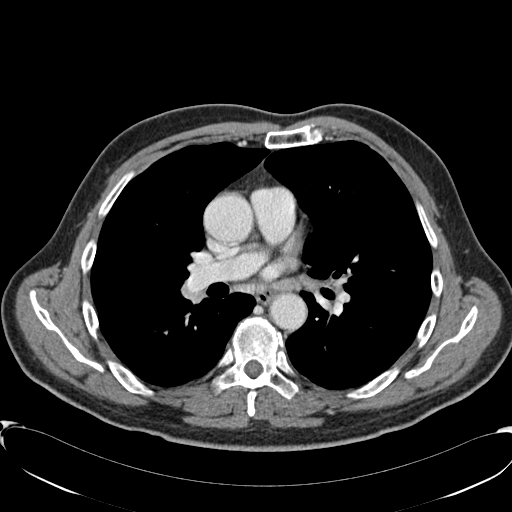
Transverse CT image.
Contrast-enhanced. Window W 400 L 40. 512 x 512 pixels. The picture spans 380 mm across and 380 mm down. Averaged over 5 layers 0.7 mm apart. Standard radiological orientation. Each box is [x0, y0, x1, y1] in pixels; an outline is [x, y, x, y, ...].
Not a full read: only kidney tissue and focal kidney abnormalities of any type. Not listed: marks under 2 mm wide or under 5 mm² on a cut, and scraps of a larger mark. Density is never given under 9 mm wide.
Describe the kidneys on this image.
No kidney is on this slice, which lies roughly 14 cm above the level of the kidney.